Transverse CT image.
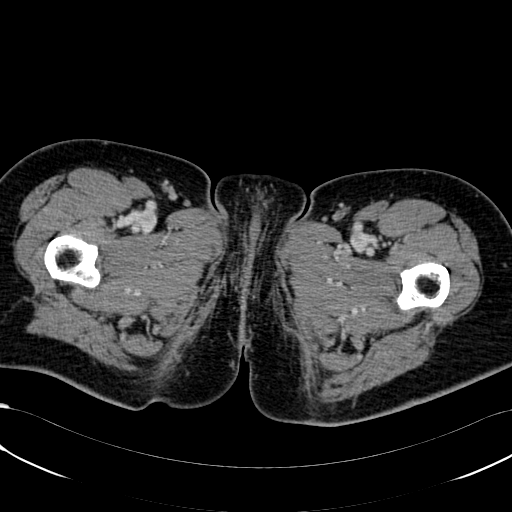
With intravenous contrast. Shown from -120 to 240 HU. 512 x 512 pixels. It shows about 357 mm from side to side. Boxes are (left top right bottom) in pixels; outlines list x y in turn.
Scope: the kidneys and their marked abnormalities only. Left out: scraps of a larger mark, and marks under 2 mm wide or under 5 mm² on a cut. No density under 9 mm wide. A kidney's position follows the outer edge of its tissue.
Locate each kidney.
No kidney is on this slice, which lies roughly 19 cm below the level of the kidneys.
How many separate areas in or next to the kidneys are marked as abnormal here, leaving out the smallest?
None.